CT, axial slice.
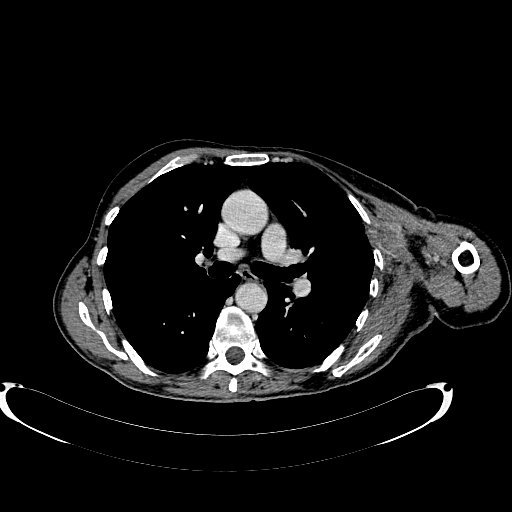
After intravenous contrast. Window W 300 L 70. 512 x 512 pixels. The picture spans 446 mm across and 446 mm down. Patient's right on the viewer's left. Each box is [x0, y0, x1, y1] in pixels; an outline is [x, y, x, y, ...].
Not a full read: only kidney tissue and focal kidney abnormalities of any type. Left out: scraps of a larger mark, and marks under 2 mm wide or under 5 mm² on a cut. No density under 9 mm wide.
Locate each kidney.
This slice is roughly 17 cm above the level of the kidneys and shows no kidney.
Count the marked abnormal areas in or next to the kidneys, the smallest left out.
None.